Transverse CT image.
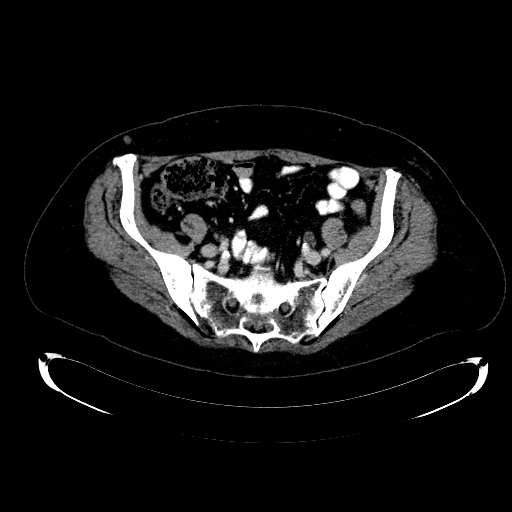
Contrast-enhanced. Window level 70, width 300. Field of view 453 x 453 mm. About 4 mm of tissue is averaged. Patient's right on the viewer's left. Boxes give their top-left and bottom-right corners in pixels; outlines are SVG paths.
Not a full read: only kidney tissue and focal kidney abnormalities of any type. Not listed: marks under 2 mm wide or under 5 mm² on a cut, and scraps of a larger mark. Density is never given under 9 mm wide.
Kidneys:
The slice lies below the level of the kidneys, by about 7 cm; no kidney tissue is cut.